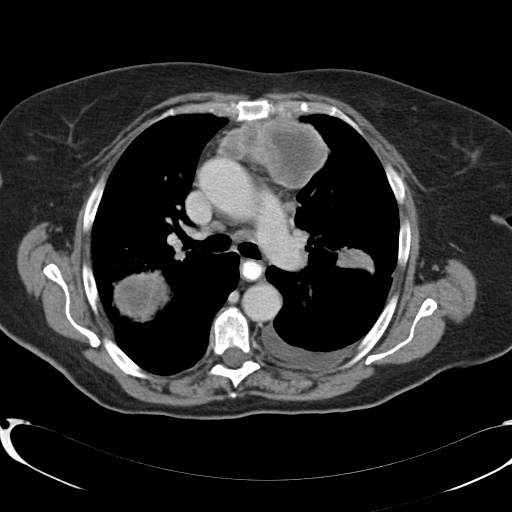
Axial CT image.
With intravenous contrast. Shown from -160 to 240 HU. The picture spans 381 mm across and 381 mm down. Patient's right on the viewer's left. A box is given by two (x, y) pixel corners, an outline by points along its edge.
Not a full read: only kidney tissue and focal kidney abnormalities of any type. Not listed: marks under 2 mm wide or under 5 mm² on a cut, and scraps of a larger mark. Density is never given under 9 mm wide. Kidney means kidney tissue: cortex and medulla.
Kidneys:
This slice is roughly 15 cm above the level of the kidneys and shows no kidney.